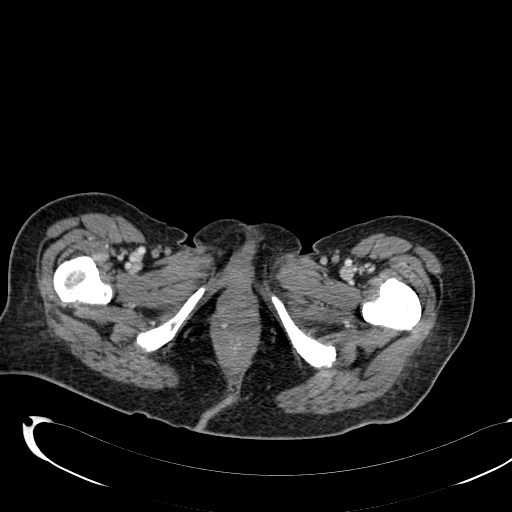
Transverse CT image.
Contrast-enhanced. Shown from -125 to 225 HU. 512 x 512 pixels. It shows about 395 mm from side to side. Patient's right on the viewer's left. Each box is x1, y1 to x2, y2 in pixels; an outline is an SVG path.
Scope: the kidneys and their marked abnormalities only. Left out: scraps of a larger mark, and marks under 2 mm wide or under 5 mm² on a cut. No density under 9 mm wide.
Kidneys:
No kidney is on this slice, which lies about 19 cm below the level of the kidneys.